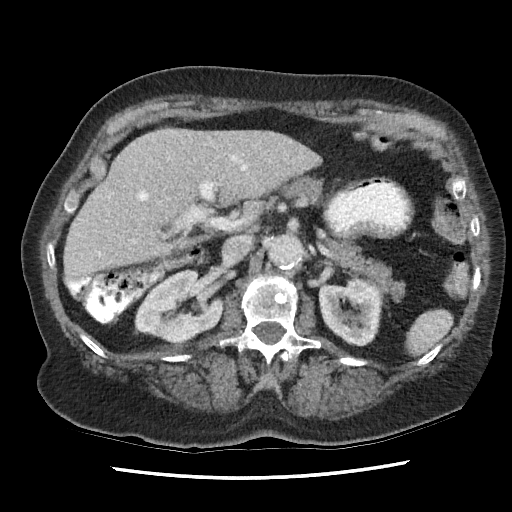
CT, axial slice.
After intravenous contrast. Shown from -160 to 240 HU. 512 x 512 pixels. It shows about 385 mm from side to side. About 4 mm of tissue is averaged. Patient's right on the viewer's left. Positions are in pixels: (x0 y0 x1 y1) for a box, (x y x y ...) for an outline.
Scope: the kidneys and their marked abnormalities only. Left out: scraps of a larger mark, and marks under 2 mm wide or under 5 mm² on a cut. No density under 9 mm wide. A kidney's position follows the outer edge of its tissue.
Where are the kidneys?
Right kidney tissue: outline (185 271 197 271 197 279 194 290 186 299 182 301 176 308 173 309 168 315 174 318 180 315 197 315 202 312 212 301 219 299 223 303 219 322 214 327 199 333 193 340 189 340 184 343 170 343 164 339 159 339 152 334 139 332 136 326 136 317 140 307 150 292 161 282 169 279 176 274); the slice crosses its mid portion. Left kidney tissue: outline (350 279 366 280 376 287 381 298 381 311 376 336 371 341 371 343 366 344 365 346 353 345 343 340 340 336 328 327 323 319 321 312 319 302 320 289 325 285 336 285 340 287 344 287).
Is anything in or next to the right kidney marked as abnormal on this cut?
No. No focal abnormality is marked in the right kidney on this image.
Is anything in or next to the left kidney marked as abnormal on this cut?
No. The left kidney shows no marked abnormality here.